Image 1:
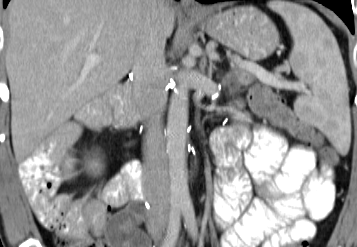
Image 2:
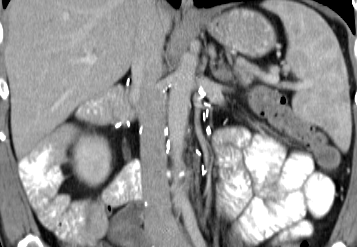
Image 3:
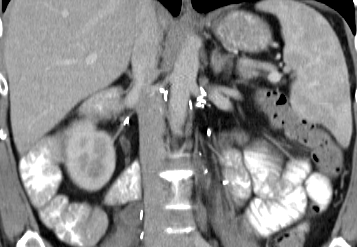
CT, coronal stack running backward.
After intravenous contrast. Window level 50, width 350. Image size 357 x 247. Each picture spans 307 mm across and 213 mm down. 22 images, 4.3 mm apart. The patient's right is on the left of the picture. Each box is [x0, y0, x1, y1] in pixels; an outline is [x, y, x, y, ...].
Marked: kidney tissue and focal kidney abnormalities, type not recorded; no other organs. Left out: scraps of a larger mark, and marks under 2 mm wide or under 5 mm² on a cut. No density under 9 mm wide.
Right kidney: first seen on image 1. On image 2, right kidney [73, 134, 112, 187].
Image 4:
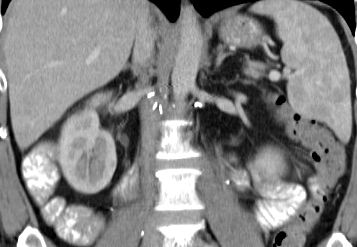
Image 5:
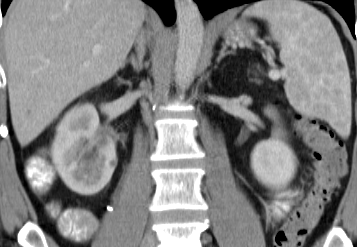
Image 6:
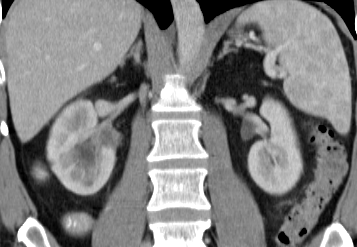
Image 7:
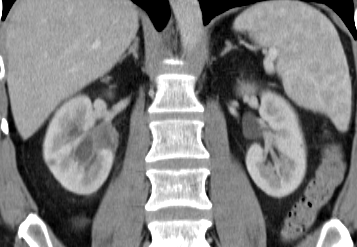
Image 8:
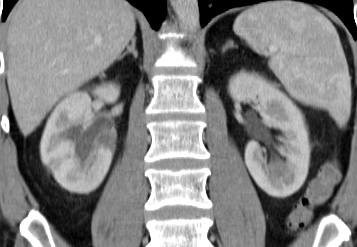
Left kidney: first seen on image 4. Image 6: right kidney outline [78, 99, 89, 100, 92, 102, 94, 106, 94, 111, 97, 117, 96, 129, 98, 131, 98, 134, 96, 135, 96, 139, 105, 139, 114, 136, 114, 130, 118, 132, 118, 143, 116, 149, 116, 159, 114, 168, 111, 172, 107, 183, 95, 195, 76, 195, 68, 190, 60, 182, 53, 172, 48, 160, 48, 145, 53, 123, 61, 111, 67, 105] and left kidney [246, 96, 305, 197]. 9 mm focal abnormality of the right kidney, medial lower pole, seen from image 4 to 5; on image 5 it is at [108, 159, 119, 168]. Focal abnormality of the right kidney, anteromedial part, at the junction of the lower pole and interpolar region, 19 mm, on images 4 to 7, widest on image 6 at [94, 123, 116, 140]; average density 40 HU.
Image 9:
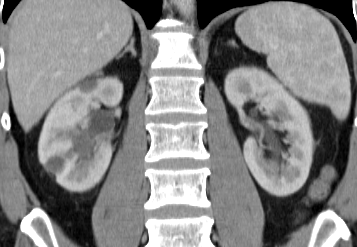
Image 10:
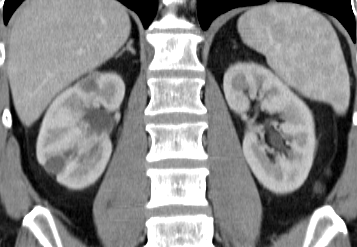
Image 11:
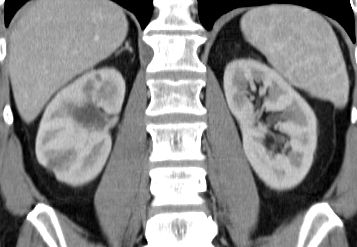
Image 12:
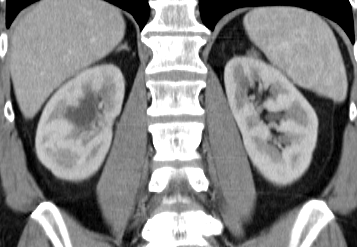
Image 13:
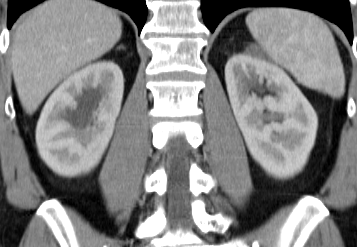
On image 10, right kidney outline [109, 72, 120, 75, 124, 82, 124, 97, 118, 111, 115, 113, 108, 113, 99, 103, 90, 103, 85, 109, 85, 117, 88, 123, 88, 131, 93, 135, 99, 134, 102, 131, 106, 131, 110, 136, 109, 160, 102, 174, 93, 185, 82, 190, 72, 190, 59, 183, 56, 179, 56, 174, 60, 172, 64, 163, 64, 161, 61, 157, 52, 157, 47, 162, 47, 169, 40, 165, 37, 157, 37, 141, 39, 130, 51, 103, 61, 92, 63, 92, 77, 82, 80, 83, 80, 86, 83, 90, 86, 92, 91, 92, 97, 87, 96, 79, 99, 79, 103, 73] and left kidney [222, 60, 318, 197]. 17 mm focal abnormality of the right kidney, lateral lower pole, seen from image 9 to 11; on image 10 it is at [45, 155, 65, 176]; about 25 HU inside, lower than the kidney tissue beside it (about 110 HU). Focal abnormality of the right kidney, anterior part, at the junction of the interpolar region and upper pole, 22 mm, on images 9 to 11, widest on image 10 at [79, 72, 103, 93]; mean about 40 HU, darker than the nearby kidney tissue (about 105 HU). A focal abnormality on the left continues beyond image 13.
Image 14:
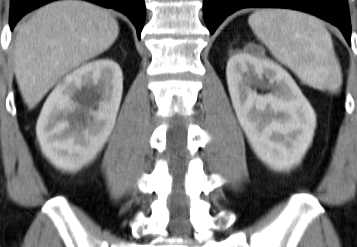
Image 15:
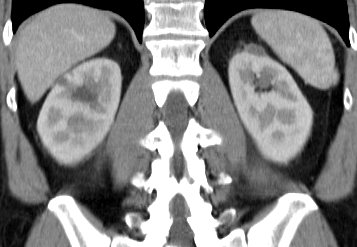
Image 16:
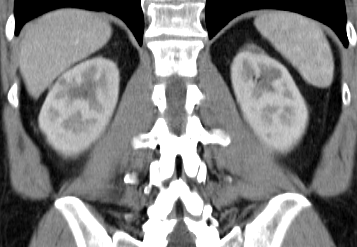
Image 15: right kidney outline [98, 57, 105, 57, 116, 61, 121, 70, 122, 88, 116, 114, 108, 133, 104, 137, 99, 146, 85, 160, 72, 165, 65, 165, 63, 163, 60, 163, 52, 155, 40, 138, 37, 130, 40, 110, 43, 107, 45, 100, 54, 85, 58, 85, 59, 87, 67, 86, 68, 85, 66, 83, 67, 80, 65, 77, 66, 74, 71, 75, 71, 71, 80, 64] and left kidney outline [246, 44, 247, 49, 251, 54, 268, 54, 290, 73, 300, 91, 307, 102, 309, 103, 313, 112, 313, 125, 310, 136, 302, 151, 288, 163, 275, 163, 262, 155, 259, 148, 247, 132, 235, 107, 229, 81, 229, 63, 234, 53, 239, 49, 243, 48]. Focal abnormality of the right kidney, lateral upper pole, seen on image 15, point (70, 74); marked on only a few slices. Focal abnormality of the left kidney, upper pole, 18 mm, seen from image 12 to 16; on image 14 it is at [244, 42, 266, 58]; attenuation near 35 HU, darker than the nearby kidney tissue (about 115 HU). The right kidney has a focal abnormality of 12 mm, lateral upper pole, on images 14 to 16, widest on image 15 at [53, 76, 69, 88]; average density 40 HU, hypodense to the adjacent parenchyma (100 HU). Another focal abnormality on the left continues beyond image 16.
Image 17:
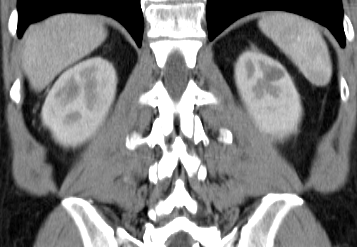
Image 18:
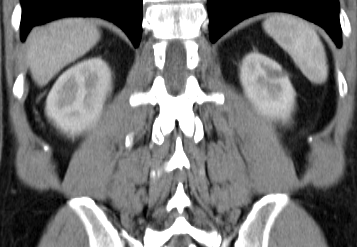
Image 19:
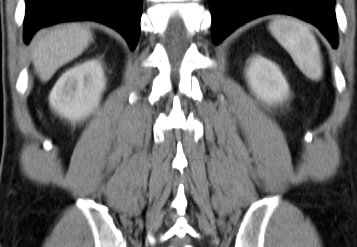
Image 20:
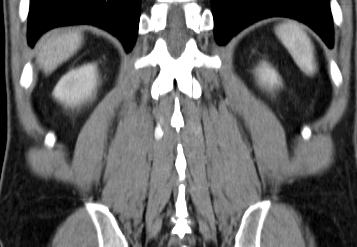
Image 19: right kidney [48, 58, 107, 122] and left kidney [244, 53, 291, 108]. Focal abnormality of the left kidney, posteromedial interpolar region, 7 mm, on images 16 to 17, widest on image 17 at [266, 133, 273, 138]. Left renal focal abnormality, posterolateral upper pole, on image 18 at point (288, 74); marked on only a few slices. Focal abnormality of the left kidney, posterolateral upper pole, seen on image 18, [281, 67, 289, 73]. Left kidney: last seen on image 20.
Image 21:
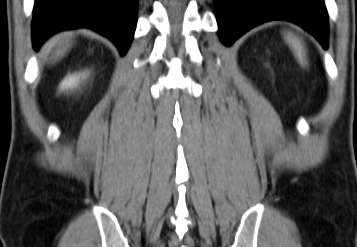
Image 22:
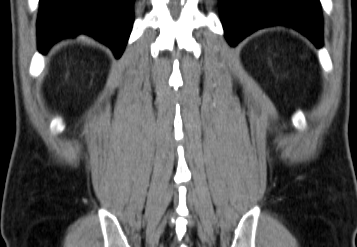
Image 21: right kidney [58, 70, 90, 92]. No focal abnormality is marked on images 21 to 22. Right kidney: last seen on image 21.
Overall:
Right kidney: about 13.5 cm long, about 280 mL of kidney tissue, six marked focal abnormalities.
The left kidney measures about 14 cm from pole to pole (tissue volume about 250 mL), with four marked focal abnormalities.